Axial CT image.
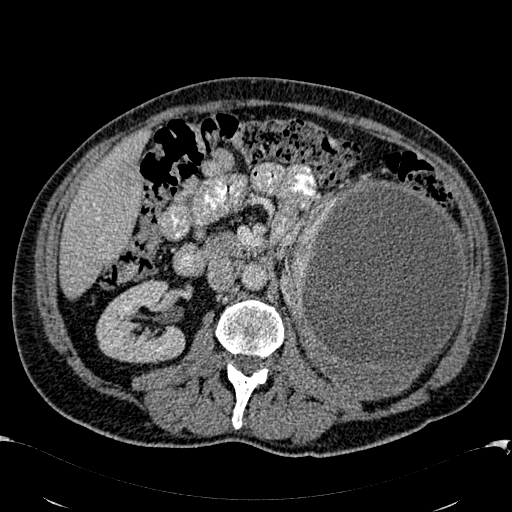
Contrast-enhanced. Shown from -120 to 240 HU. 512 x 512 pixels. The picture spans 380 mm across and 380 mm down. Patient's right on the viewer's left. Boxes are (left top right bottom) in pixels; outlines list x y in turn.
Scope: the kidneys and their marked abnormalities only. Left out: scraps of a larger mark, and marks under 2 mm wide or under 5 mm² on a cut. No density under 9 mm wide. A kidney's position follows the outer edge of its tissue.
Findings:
Right kidney tissue: outline (151 280 154 280 155 282 166 283 167 290 158 302 152 303 151 305 140 306 132 313 130 316 132 334 142 341 154 341 156 338 161 337 163 334 165 334 168 329 174 327 176 330 181 331 183 339 185 340 185 345 183 346 182 351 177 356 174 357 166 358 163 360 148 361 122 361 114 358 113 356 101 352 100 343 98 341 97 342 96 337 97 325 98 321 108 308 110 303 114 301 121 293 140 284 150 282); the slice crosses its middle third. Left kidney tissue: outline (364 180 386 180 386 183 371 183 365 185 353 191 340 200 325 217 311 244 306 259 302 280 302 310 306 320 310 325 319 343 329 353 348 363 365 367 390 367 427 361 414 380 402 392 391 397 379 399 363 399 353 397 351 394 336 385 314 365 293 323 287 301 285 299 284 300 284 293 282 292 280 286 280 281 284 272 287 276 288 276 289 257 295 240 316 205 322 199 336 190 344 186 359 184 362 183 360 181).
The left kidney has a focal abnormality of 13.9 x 12.2 cm, outline (370 183 402 184 420 193 434 204 447 217 456 232 462 247 464 275 467 285 464 303 462 305 462 313 458 318 449 340 446 343 444 342 426 361 391 367 364 367 347 363 328 353 319 344 303 315 302 279 304 268 311 243 321 223 330 209 339 200 352 191); average density 15 HU, near water density.
No focal abnormality is recorded in the right kidney on this cut.